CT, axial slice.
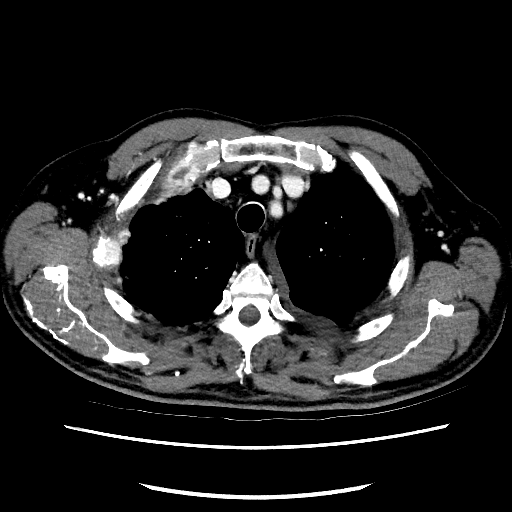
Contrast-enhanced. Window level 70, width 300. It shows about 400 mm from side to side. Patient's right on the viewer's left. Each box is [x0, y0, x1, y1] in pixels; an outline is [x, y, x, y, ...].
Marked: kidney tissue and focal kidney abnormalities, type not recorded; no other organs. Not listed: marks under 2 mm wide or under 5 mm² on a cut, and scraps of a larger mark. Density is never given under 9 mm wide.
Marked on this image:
No kidney is on this slice, which lies about 20 cm above the level of the kidneys.